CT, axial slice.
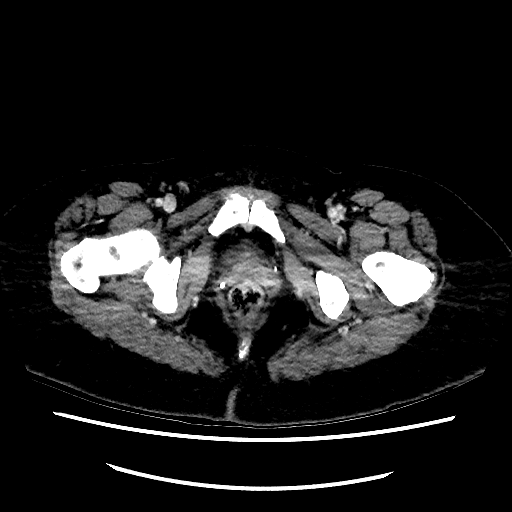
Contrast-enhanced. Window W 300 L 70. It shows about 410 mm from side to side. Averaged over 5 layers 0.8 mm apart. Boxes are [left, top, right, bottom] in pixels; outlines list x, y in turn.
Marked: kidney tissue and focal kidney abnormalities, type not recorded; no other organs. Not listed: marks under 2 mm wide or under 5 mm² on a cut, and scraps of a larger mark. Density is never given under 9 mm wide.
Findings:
The slice lies below the level of the kidneys, by roughly 15 cm; no kidney tissue is cut.